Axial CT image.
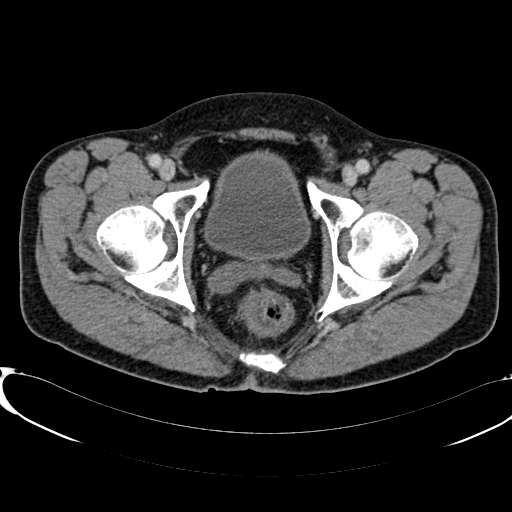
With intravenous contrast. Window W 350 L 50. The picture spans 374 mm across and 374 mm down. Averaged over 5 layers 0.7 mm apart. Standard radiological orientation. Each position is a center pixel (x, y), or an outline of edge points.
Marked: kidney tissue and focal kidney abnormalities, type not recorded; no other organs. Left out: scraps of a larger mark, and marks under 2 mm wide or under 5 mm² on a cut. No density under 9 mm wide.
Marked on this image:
The slice lies below the level of the kidneys, by about 19 cm; no kidney tissue is cut.